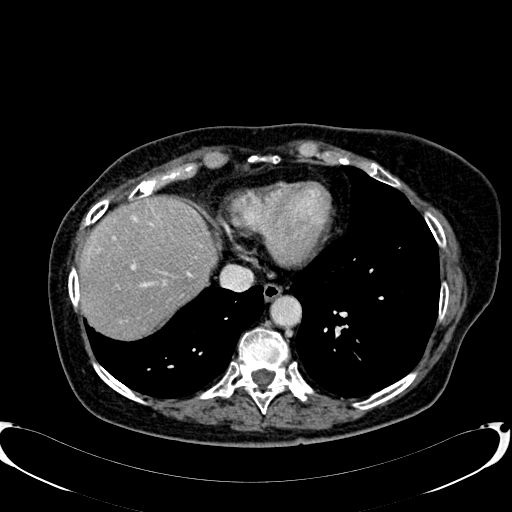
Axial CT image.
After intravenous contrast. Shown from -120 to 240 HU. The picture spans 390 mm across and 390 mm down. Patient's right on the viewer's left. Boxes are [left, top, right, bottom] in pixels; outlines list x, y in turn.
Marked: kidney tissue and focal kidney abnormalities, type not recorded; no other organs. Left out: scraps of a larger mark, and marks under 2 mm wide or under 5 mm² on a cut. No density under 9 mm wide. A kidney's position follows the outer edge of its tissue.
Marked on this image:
This slice is roughly 7 cm above the level of the kidney and shows no kidney.